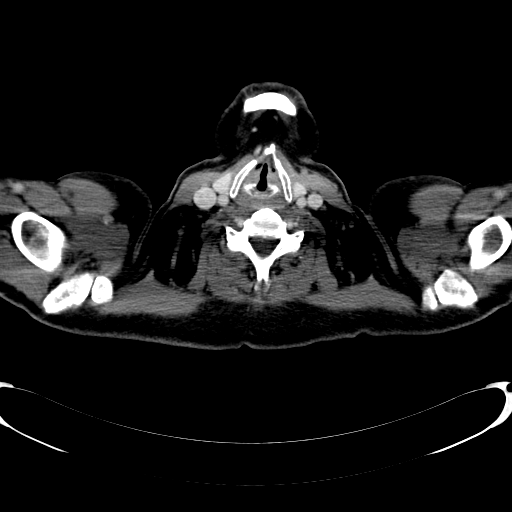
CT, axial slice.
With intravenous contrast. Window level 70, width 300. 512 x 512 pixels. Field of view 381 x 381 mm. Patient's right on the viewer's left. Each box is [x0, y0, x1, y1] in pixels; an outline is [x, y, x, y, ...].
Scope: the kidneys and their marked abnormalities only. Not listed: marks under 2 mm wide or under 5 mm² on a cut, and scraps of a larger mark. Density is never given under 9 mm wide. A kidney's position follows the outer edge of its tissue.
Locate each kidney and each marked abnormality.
This slice is roughly 27 cm above the level of the kidneys and shows no kidney.